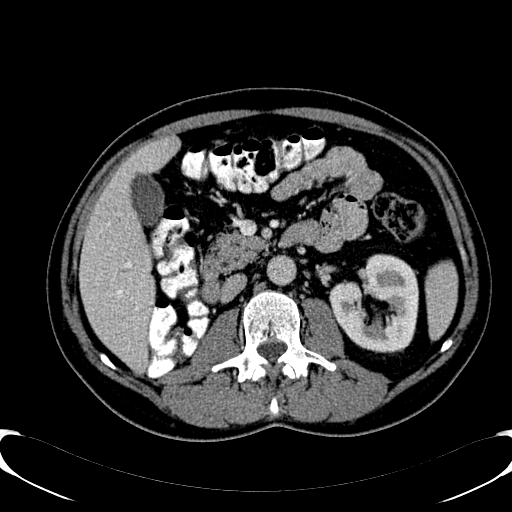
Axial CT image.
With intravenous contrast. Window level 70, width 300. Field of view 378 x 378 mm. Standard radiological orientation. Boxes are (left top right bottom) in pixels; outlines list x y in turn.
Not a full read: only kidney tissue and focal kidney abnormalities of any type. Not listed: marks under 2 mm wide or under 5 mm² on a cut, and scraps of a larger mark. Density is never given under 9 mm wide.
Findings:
There is no right kidney. Left kidney (328 253 421 354).
No lesion is recorded in the left kidney on this cut.